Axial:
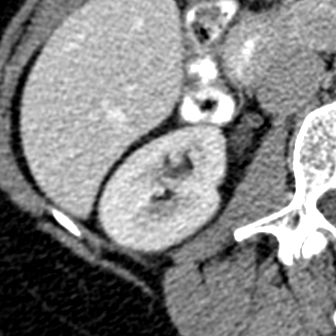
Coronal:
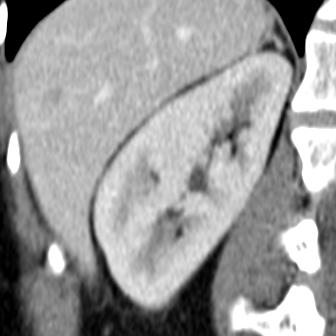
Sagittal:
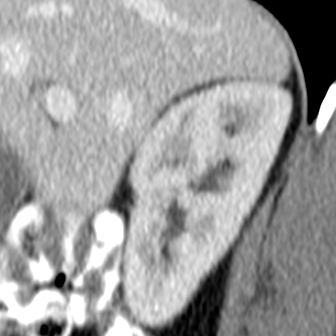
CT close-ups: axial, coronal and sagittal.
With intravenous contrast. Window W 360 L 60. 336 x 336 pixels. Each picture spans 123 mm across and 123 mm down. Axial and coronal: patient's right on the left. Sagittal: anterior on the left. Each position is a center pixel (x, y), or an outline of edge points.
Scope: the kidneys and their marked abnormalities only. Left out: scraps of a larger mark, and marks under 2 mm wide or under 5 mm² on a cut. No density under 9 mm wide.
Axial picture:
Right kidney tissue: outline (181, 129) (211, 129) (214, 131) (220, 131) (223, 141) (226, 142) (226, 173) (223, 175) (220, 185) (217, 186) (217, 207) (215, 212) (192, 235) (177, 239) (173, 245) (166, 245) (162, 249) (134, 250) (125, 248) (124, 245) (116, 245) (105, 231) (103, 223) (99, 220) (99, 204) (103, 201) (103, 196) (105, 191) (108, 189) (110, 180) (113, 179) (114, 174) (127, 163) (127, 159) (130, 159) (140, 148) (150, 142) (153, 142) (156, 138) (167, 136) (172, 134) (174, 131).
No focal abnormality is marked in the right kidney on this image.
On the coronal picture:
Right kidney tissue: outline (261, 51) (283, 53) (292, 71) (288, 96) (271, 137) (271, 143) (266, 156) (262, 178) (246, 198) (241, 208) (214, 247) (174, 296) (157, 308) (144, 307) (130, 298) (116, 281) (108, 264) (104, 250) (99, 243) (94, 217) (97, 195) (102, 180) (121, 151) (154, 115) (172, 105) (187, 91) (216, 76) (253, 53).
No focal abnormality is marked in the right kidney on this image.
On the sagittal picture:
Right kidney tissue: outline (234, 81) (253, 81) (272, 85) (286, 91) (292, 102) (289, 125) (286, 128) (284, 137) (280, 142) (278, 155) (269, 169) (267, 180) (240, 227) (236, 239) (231, 247) (219, 264) (204, 277) (193, 292) (184, 309) (169, 324) (158, 328) (147, 327) (140, 323) (131, 311) (125, 299) (124, 282) (125, 251) (129, 245) (131, 214) (134, 208) (134, 199) (131, 189) (131, 171) (136, 158) (137, 150) (143, 140) (164, 116) (185, 98) (202, 90).
No focal abnormality is recorded in the right kidney on this cut.